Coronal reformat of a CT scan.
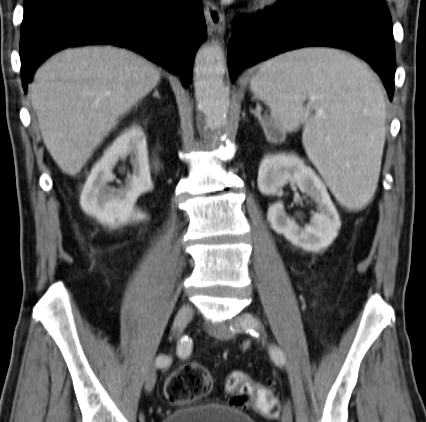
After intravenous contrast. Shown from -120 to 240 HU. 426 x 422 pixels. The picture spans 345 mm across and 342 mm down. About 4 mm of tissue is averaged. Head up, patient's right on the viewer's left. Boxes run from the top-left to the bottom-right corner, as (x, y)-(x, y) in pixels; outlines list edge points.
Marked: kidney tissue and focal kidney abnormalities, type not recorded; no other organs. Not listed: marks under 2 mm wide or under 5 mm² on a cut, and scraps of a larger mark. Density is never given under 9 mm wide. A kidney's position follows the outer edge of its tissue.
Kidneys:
Right kidney tissue: (79, 124)-(154, 228). The left renal parenchyma is at (255, 151)-(343, 255).
Lesion of the right kidney, at (148, 156)-(163, 173); only its edge is cut here.